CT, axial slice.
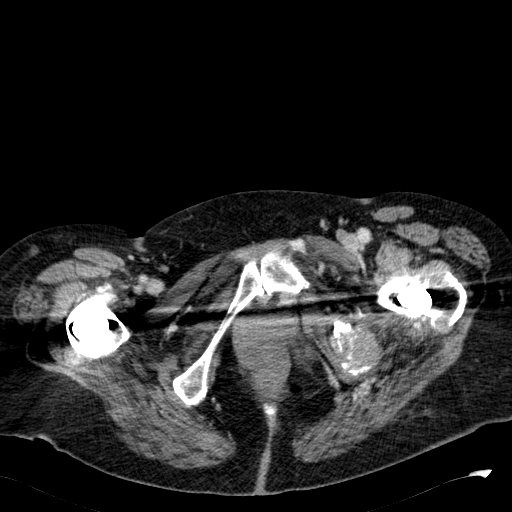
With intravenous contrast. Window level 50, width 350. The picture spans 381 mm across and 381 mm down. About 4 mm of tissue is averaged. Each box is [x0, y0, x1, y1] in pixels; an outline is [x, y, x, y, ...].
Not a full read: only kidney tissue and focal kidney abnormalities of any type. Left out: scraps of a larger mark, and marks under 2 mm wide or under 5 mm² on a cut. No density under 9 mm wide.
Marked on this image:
The slice lies below the level of the kidneys, by about 17 cm; no kidney tissue is cut.